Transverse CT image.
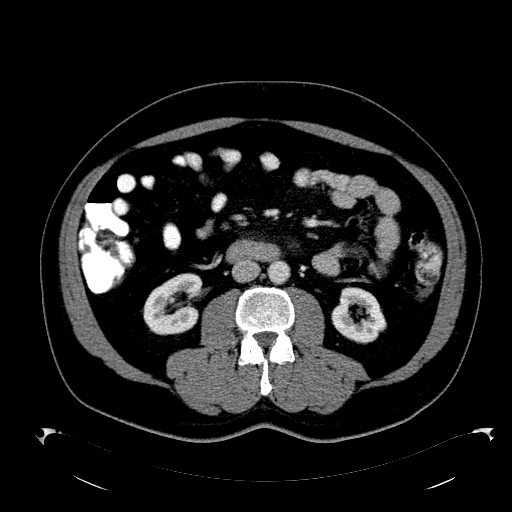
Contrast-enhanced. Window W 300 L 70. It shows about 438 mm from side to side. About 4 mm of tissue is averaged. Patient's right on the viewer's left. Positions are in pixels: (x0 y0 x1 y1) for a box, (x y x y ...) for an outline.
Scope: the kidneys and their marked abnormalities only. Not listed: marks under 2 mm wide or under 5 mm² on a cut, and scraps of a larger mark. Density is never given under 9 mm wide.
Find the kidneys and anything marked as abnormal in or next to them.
Right kidney (142 271 204 336). Left kidney (330 286 389 344), cut through its lower pole.
5 x 4 mm abnormality of the left kidney, posterolateral part, at (366 326 373 334).
The right kidney shows no marked abnormality here.